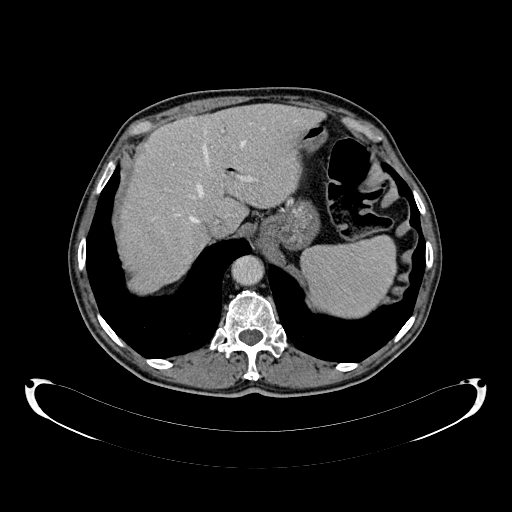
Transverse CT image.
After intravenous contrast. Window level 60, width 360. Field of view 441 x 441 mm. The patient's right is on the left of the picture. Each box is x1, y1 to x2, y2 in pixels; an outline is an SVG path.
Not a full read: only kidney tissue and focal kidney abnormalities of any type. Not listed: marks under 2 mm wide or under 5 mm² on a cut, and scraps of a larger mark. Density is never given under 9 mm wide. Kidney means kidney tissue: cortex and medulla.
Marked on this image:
This slice is less than 3 cm above the level of the kidneys and shows no kidney.